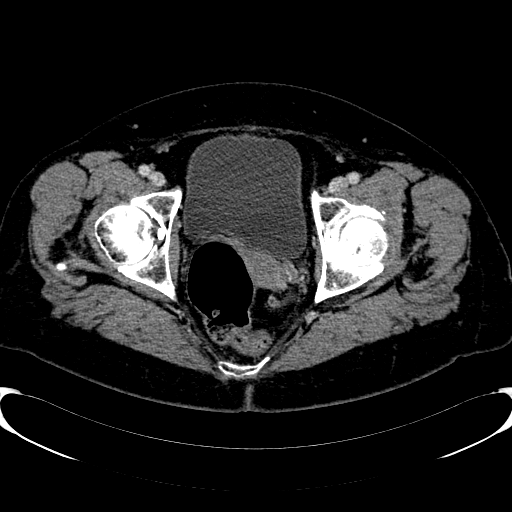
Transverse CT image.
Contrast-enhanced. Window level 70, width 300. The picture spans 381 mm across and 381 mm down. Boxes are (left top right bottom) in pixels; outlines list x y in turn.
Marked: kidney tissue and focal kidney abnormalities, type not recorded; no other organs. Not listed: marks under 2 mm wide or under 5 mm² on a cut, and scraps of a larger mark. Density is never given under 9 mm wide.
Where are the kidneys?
This slice is about 12 cm below the level of the kidneys and shows no kidney.
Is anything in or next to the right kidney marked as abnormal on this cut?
No.
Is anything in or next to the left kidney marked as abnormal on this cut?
No.